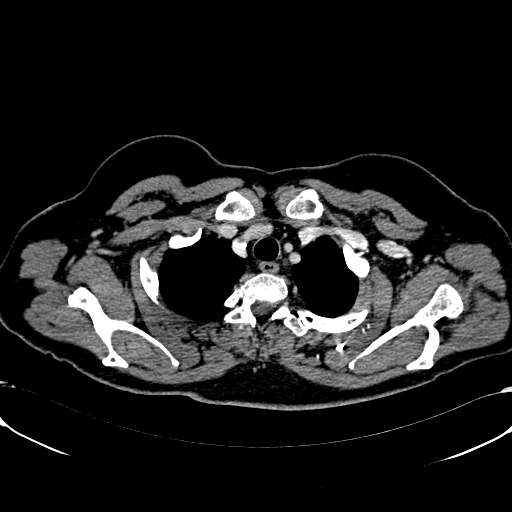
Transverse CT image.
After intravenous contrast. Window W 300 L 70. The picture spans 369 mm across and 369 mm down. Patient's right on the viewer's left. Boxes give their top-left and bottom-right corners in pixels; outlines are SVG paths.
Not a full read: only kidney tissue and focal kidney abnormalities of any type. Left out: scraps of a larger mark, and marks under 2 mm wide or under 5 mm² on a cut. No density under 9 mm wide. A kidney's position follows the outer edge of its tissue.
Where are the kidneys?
The slice lies above the level of the kidneys, by roughly 22 cm; no kidney tissue is cut.
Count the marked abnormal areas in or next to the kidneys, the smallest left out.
None.